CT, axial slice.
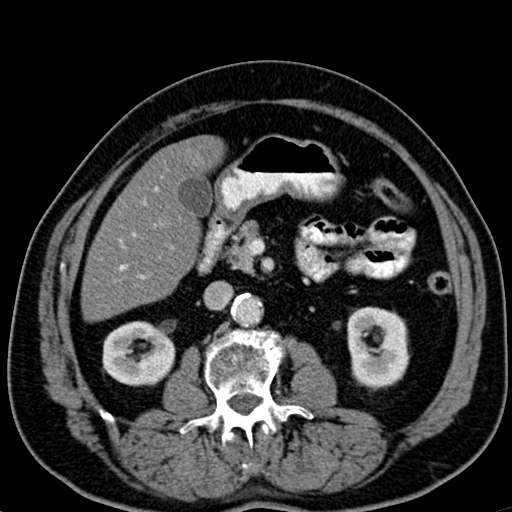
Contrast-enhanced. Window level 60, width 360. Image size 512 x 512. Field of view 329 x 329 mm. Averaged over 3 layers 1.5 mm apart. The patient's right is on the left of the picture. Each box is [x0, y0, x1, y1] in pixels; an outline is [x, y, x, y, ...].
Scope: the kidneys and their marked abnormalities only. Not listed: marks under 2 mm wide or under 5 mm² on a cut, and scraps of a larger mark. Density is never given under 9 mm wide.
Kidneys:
The right renal parenchyma is at [101, 320, 178, 387], at the level of its lower pole. Left kidney tissue: [345, 305, 410, 390], cut through its lower pole.
No focal abnormality is marked in either kidney on this image.